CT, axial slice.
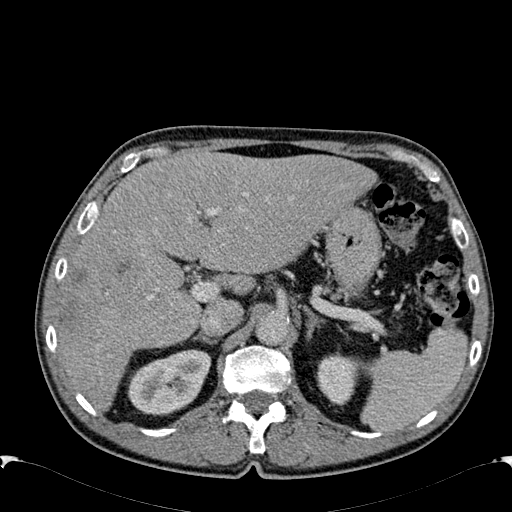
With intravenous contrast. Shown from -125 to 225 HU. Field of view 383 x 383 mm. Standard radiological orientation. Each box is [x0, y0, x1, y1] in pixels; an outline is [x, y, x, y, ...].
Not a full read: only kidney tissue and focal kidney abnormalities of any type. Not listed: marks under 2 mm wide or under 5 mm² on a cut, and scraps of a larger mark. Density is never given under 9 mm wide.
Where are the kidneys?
Right kidney tissue: [127, 348, 213, 416], at the level of its upper pole. Left kidney [316, 353, 358, 406], cut through its upper pole.
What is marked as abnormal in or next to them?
No focal abnormality is marked in either kidney on this image.